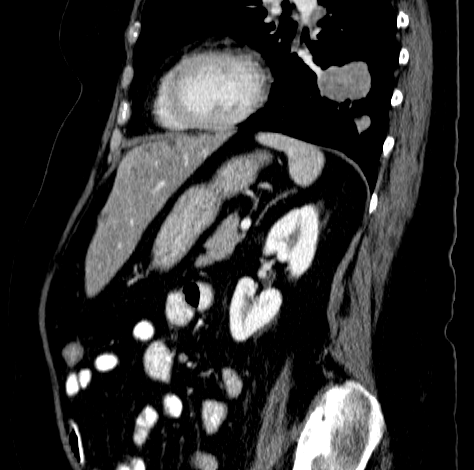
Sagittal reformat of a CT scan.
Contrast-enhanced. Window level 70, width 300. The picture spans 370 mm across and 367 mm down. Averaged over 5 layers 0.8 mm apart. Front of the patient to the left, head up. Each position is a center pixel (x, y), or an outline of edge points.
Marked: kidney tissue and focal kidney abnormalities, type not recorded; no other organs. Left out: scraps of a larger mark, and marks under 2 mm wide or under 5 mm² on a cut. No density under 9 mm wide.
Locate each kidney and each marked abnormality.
Left kidney tissue: in two parts, outline (245, 276) (251, 277) (253, 279) (253, 286) (255, 288) (251, 300) (253, 302) (255, 301) (267, 288) (277, 289) (280, 292) (282, 298) (280, 307) (275, 315) (267, 323) (252, 334) (249, 338) (242, 342) (238, 342) (233, 338) (230, 330) (230, 305) (239, 281) and outline (306, 205) (314, 206) (318, 216) (319, 232) (317, 243) (313, 259) (307, 269) (300, 276) (293, 277) (289, 272) (292, 268) (288, 266) (288, 263) (286, 261) (279, 260) (274, 254) (266, 255) (265, 248) (270, 231) (274, 225) (285, 215) (290, 213) (293, 209) (299, 209).